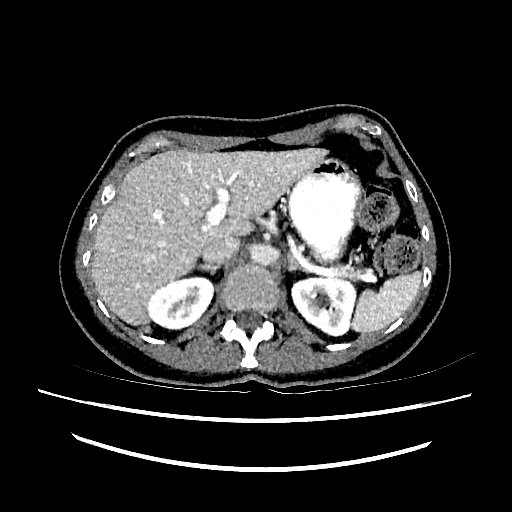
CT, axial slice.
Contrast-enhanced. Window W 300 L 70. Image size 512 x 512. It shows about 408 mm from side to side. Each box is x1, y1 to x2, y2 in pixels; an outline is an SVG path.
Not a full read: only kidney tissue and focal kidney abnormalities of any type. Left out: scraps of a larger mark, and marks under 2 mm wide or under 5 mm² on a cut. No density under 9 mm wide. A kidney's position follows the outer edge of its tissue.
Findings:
The right renal parenchyma is at x1=147 y1=275 x2=216 y2=331; the slice crosses its upper third. The left renal parenchyma is at x1=289 y1=276 x2=358 y2=339; the slice crosses its upper third.
No abnormality is recorded in either kidney on this cut.